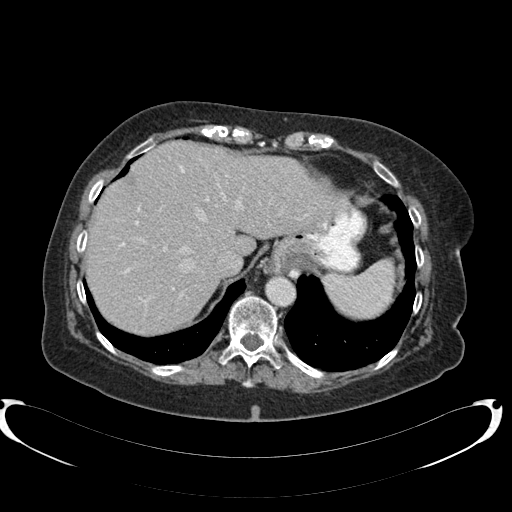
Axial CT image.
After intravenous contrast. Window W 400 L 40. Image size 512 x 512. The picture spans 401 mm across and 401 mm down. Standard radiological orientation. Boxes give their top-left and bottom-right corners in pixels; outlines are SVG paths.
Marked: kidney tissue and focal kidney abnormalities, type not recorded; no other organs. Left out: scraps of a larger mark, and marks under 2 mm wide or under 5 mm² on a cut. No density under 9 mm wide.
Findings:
This slice is about 3 cm above the level of the kidneys and shows no kidney.